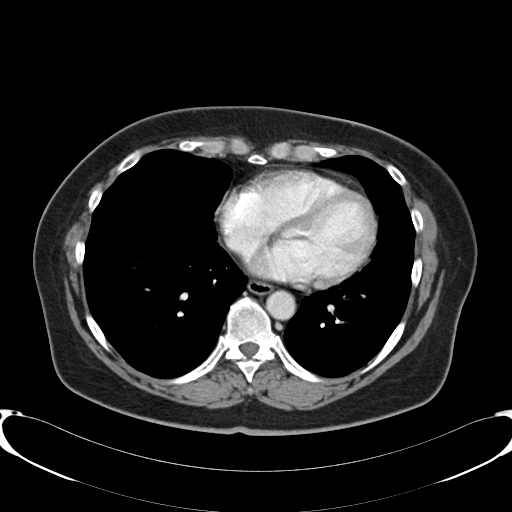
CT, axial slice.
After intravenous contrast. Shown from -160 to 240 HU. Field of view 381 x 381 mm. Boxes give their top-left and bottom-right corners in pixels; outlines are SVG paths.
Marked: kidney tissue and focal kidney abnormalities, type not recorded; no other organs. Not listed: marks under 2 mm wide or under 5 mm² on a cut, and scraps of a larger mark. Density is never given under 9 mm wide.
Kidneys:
The slice lies above the level of the kidneys, by roughly 10 cm; no kidney tissue is cut.